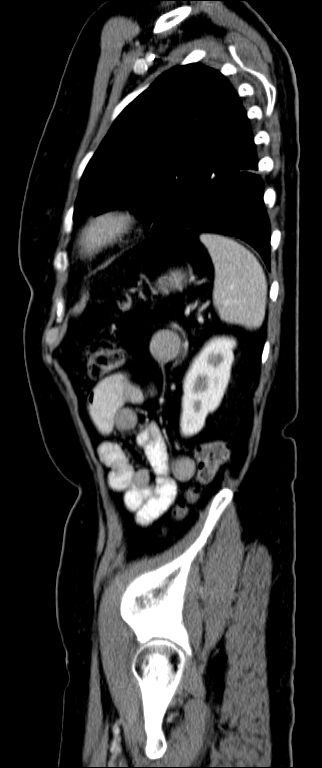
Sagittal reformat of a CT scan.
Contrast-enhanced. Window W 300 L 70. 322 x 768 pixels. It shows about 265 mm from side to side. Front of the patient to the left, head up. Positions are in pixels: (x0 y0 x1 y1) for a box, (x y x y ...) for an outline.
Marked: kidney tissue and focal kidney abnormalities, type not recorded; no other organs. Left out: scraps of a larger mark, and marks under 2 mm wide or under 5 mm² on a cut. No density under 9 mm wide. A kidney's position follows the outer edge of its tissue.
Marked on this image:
Left kidney (179 335 237 438).
No focal abnormality is recorded in the left kidney on this cut.